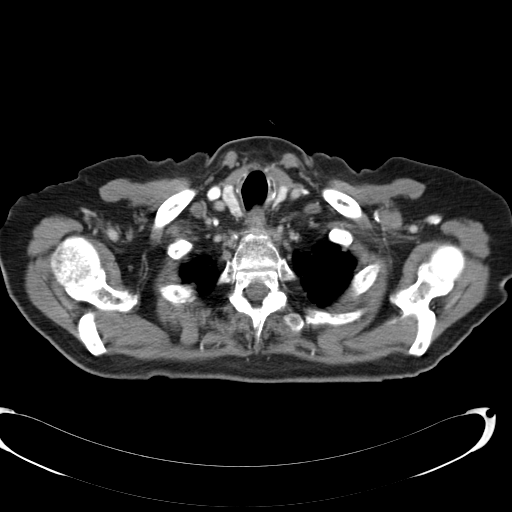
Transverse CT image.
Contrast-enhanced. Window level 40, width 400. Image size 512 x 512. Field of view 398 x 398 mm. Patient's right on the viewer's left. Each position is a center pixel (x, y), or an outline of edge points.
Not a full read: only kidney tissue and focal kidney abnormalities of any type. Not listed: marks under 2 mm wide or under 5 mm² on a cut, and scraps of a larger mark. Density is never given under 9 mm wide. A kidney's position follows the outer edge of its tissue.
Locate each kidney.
This slice is about 24 cm above the level of the kidneys and shows no kidney.
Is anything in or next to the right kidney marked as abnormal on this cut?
No.
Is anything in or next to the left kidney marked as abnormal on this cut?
No.